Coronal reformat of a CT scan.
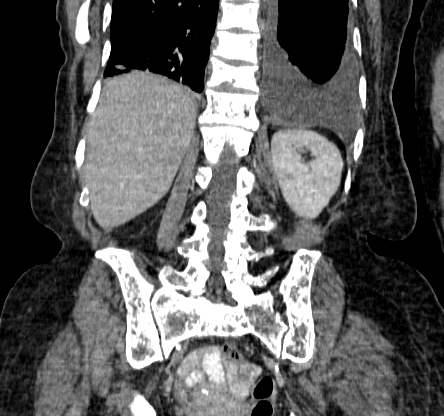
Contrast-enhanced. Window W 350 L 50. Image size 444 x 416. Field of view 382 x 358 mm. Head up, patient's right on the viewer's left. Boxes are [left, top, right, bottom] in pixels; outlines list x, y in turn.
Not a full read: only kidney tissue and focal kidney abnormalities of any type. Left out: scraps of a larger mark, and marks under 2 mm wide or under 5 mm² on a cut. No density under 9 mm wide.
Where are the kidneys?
The right kidney is not seen on this cut. Left kidney tissue: outline [285, 129, 301, 129, 303, 131, 315, 131, 318, 134, 321, 134, 338, 148, 344, 162, 343, 171, 340, 177, 340, 185, 338, 189, 329, 201, 328, 205, 315, 218, 303, 218, 295, 214, 287, 204, 282, 193, 281, 187, 277, 181, 276, 173, 274, 171, 272, 164, 271, 139, 275, 131, 283, 131].
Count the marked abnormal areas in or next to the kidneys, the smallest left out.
None to list on this cut.